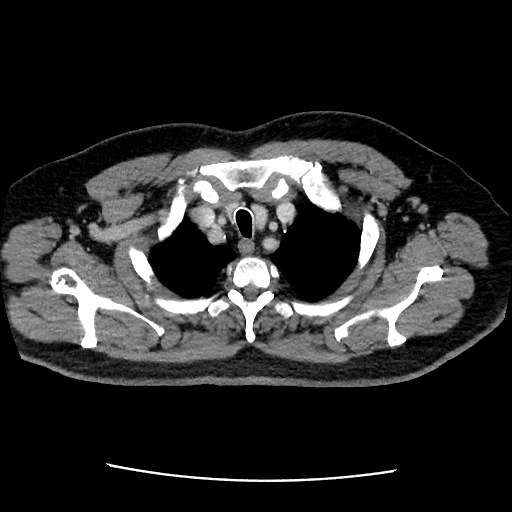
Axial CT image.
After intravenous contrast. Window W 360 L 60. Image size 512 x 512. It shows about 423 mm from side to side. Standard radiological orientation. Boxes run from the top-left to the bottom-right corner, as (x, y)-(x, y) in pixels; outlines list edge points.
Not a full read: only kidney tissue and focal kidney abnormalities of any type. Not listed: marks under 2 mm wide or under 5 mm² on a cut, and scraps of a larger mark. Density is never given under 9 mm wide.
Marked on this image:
This slice is about 25 cm above the level of the kidneys and shows no kidney.